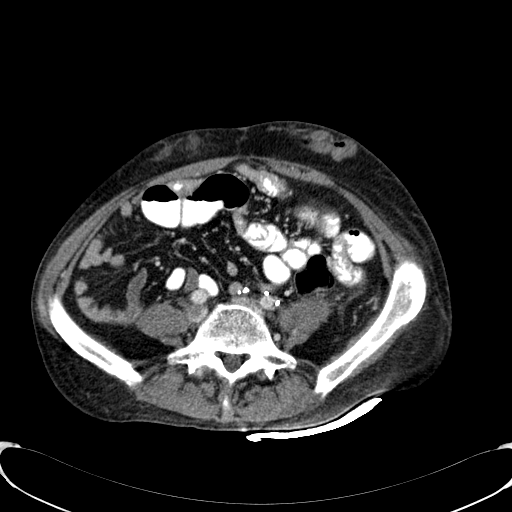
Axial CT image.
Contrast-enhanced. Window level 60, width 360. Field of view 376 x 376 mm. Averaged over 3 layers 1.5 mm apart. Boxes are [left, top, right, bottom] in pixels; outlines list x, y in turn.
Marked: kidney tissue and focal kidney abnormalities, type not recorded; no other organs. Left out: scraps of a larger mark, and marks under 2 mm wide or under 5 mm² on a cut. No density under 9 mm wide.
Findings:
No kidney is on this slice, which lies roughly 4 cm below the level of the kidneys.